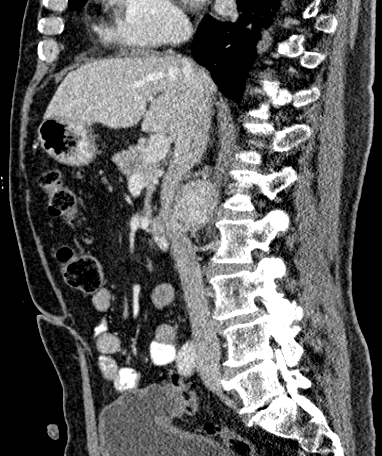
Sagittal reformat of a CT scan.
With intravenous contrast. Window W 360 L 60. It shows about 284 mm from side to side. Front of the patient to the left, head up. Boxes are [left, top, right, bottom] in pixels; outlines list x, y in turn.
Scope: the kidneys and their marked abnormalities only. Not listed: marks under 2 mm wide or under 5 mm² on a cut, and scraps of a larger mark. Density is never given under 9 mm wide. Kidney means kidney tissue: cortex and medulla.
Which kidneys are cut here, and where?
Right kidney [174, 176, 218, 233], as outlined; it is close to the midline and possibly not kidney.
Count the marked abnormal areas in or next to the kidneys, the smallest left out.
None.
No focal abnormality is marked in the right kidney on this image.